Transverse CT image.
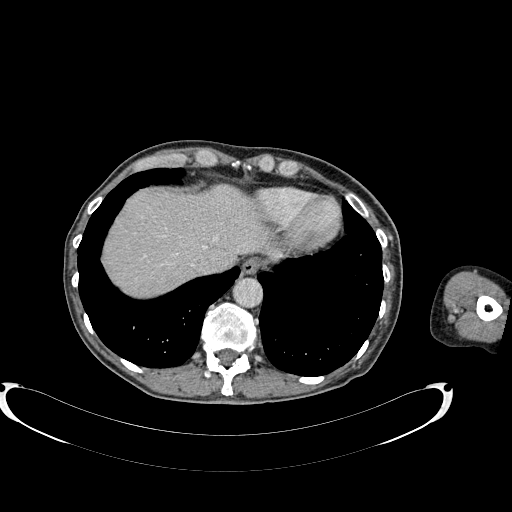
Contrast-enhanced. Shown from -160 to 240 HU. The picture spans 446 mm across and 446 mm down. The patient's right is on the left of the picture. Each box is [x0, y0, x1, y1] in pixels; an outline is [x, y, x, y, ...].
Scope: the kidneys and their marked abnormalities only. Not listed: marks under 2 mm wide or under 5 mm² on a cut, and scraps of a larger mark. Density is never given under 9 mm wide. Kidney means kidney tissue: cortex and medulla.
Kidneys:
The slice lies above the level of the kidneys, by about 4 cm; no kidney tissue is cut.